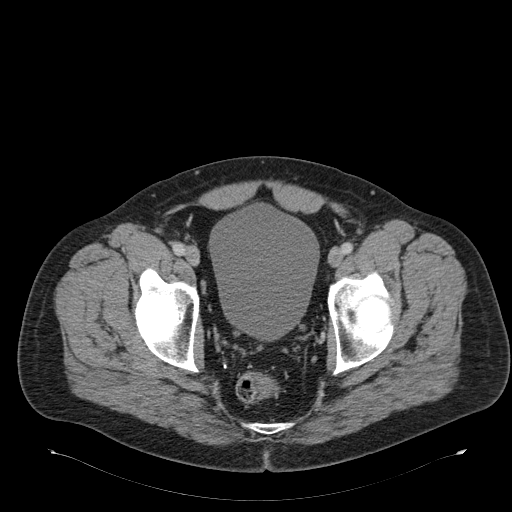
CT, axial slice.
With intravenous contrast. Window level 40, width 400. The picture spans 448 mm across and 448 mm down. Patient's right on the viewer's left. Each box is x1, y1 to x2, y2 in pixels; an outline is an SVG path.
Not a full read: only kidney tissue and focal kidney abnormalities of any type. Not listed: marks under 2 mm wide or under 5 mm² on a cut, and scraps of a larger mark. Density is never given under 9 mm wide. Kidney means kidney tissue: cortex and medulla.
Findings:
This slice is roughly 19 cm below the level of the kidneys and shows no kidney.